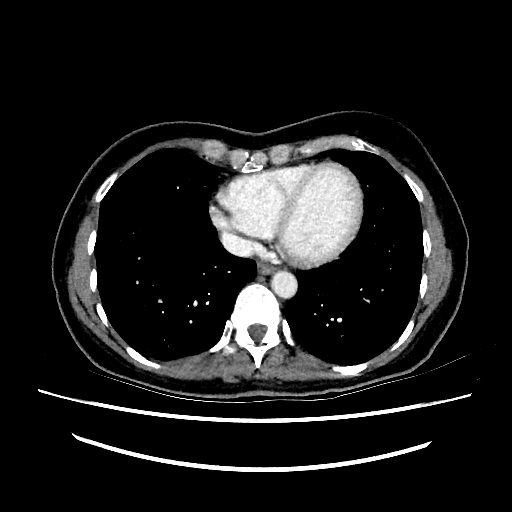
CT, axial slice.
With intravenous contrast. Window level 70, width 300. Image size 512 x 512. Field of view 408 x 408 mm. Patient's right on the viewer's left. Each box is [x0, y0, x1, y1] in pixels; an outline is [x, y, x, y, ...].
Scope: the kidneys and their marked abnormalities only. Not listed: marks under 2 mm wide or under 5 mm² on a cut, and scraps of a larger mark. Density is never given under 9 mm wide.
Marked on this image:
No kidney is on this slice, which lies about 6 cm above the level of the kidneys.